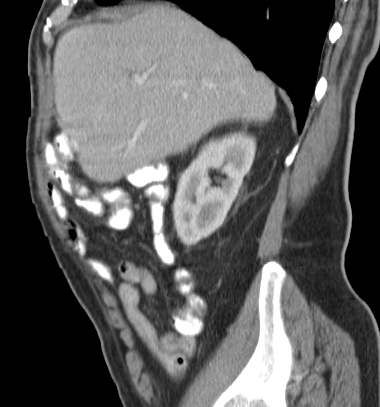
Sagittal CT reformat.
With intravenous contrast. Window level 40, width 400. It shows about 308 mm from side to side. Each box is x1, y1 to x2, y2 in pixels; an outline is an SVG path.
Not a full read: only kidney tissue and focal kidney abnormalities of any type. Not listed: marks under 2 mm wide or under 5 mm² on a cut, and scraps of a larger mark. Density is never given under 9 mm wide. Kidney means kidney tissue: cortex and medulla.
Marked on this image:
Right kidney tissue: outline M238 130L249 131L254 139L256 149L253 162L245 175V178L234 199L229 210V213L216 231V233L192 244L184 243L180 240L181 238L177 233L173 216L174 200L178 182L190 162L206 144L226 133Z.
The right kidney shows no marked focal lesion here.